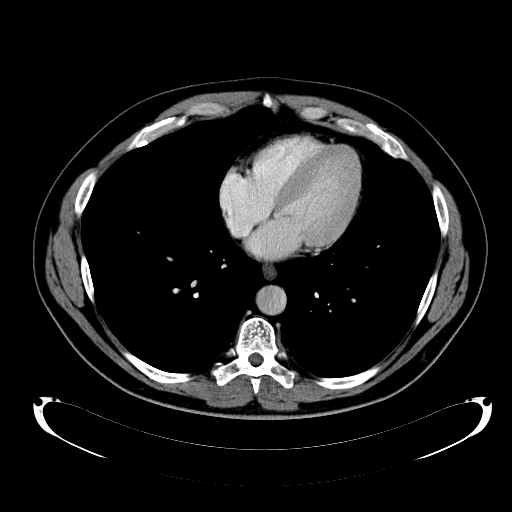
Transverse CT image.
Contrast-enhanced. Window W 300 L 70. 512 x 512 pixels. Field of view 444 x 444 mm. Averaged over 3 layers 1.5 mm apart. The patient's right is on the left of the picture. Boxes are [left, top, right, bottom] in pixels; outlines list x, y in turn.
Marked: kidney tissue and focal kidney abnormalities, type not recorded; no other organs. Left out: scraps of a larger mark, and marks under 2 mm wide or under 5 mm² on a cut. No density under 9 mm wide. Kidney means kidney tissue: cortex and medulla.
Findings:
This slice is about 11 cm above the level of the kidneys and shows no kidney.